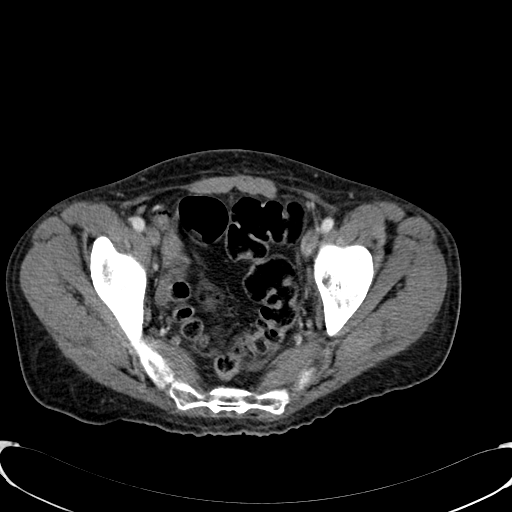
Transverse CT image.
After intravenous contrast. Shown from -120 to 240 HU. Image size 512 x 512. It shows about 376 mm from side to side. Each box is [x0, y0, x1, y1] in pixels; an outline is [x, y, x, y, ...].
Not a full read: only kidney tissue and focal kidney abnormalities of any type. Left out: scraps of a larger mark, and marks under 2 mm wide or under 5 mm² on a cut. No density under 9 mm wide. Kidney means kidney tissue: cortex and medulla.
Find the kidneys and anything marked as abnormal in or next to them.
This slice is roughly 13 cm below the level of the kidneys and shows no kidney.